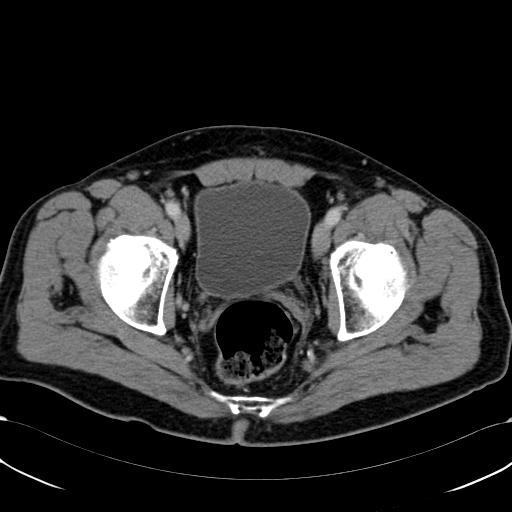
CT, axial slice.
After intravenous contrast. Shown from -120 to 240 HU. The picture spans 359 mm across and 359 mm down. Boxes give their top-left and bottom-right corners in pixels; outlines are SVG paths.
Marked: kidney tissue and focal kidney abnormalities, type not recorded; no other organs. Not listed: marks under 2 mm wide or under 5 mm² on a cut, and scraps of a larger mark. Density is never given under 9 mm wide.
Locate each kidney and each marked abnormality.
The slice lies below the level of the kidneys, by roughly 14 cm; no kidney tissue is cut.